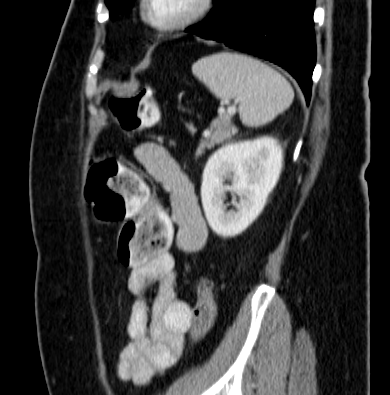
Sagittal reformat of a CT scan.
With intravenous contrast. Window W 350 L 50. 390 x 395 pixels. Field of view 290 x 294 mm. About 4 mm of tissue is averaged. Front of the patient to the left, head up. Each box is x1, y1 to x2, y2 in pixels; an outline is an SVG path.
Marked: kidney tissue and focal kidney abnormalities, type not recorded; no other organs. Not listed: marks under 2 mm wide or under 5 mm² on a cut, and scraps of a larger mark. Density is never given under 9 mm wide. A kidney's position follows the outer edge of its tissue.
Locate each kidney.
Left kidney x1=198 y1=134 x2=285 y2=242.
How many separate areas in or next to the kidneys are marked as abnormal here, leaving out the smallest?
None to list on this cut.